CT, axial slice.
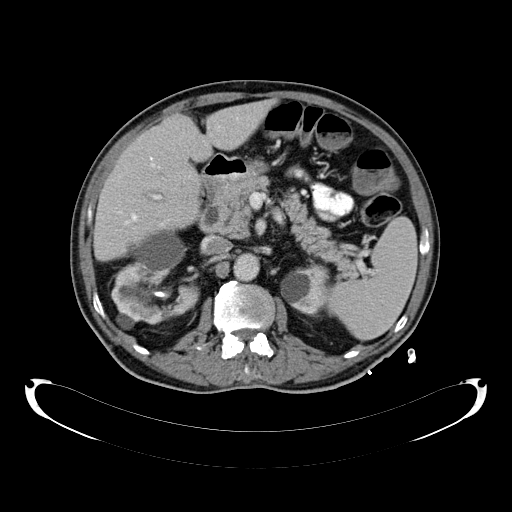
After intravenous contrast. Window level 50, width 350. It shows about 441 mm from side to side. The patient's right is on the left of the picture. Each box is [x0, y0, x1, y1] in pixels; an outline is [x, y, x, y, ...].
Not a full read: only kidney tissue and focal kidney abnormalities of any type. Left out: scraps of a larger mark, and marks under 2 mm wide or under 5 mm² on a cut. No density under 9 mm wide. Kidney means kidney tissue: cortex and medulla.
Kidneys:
Right kidney tissue: outline [134, 261, 140, 262, 153, 271, 168, 271, 159, 281, 145, 281, 141, 289, 133, 284, 125, 285, 120, 290, 123, 295, 133, 298, 140, 297, 140, 299, 146, 304, 155, 306, 167, 312, 171, 310, 176, 305, 180, 297, 181, 289, 194, 287, 199, 293, 199, 300, 197, 304, 183, 315, 179, 317, 168, 316, 163, 322, 159, 322, 155, 325, 149, 325, 144, 322, 135, 322, 129, 316, 119, 312, 116, 304, 112, 300, 112, 289, 114, 287, 116, 277, 120, 271, 133, 264]. Left kidney tissue: outline [300, 266, 321, 266, 326, 270, 327, 273, 325, 294, 322, 305, 317, 313, 312, 315, 302, 314, 288, 304, 288, 302, 293, 303, 298, 301, 310, 289, 309, 279, 302, 273, 296, 271, 293, 272, 295, 268], cut through its upper pole.
1.6 x 1.3 cm focal lesion of the right kidney, posterolateral part, at [116, 312, 135, 331]; about 5 HU inside, close to water in density. The right kidney has a focal lesion of 1.8 x 1.2 cm, lateral part, at [119, 283, 142, 299]; mean about 20 HU, lower than the kidney tissue beside it (about 95 HU). Focal lesion of the right kidney, anterior part, 4.4 x 3.5 cm, outline [164, 229, 174, 230, 178, 234, 184, 247, 183, 258, 172, 270, 169, 269, 164, 271, 152, 271, 136, 261, 133, 253, 136, 247, 147, 236, 154, 232]; attenuation near 15 HU, near water density, hypodense to the adjacent parenchyma (75 HU). The left kidney has a focal lesion of 2.8 x 2.4 cm, medial part, at [280, 270, 311, 304]; mean about 0 HU, close to water in density.